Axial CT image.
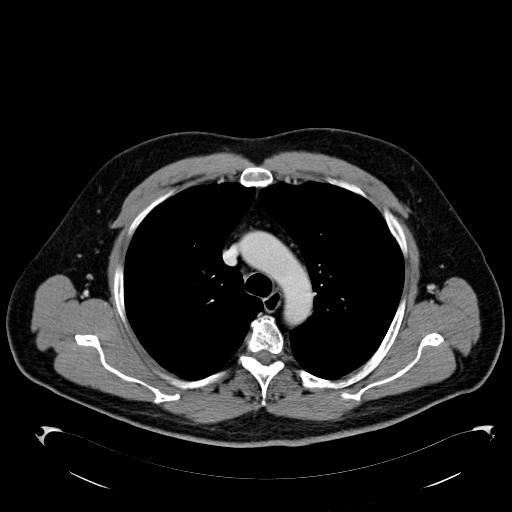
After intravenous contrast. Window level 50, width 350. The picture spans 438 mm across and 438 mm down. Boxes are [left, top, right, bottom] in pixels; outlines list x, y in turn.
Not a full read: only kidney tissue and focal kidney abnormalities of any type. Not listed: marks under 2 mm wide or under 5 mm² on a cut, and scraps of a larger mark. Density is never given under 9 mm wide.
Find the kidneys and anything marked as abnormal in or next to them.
No kidney is on this slice, which lies roughly 21 cm above the level of the kidneys.